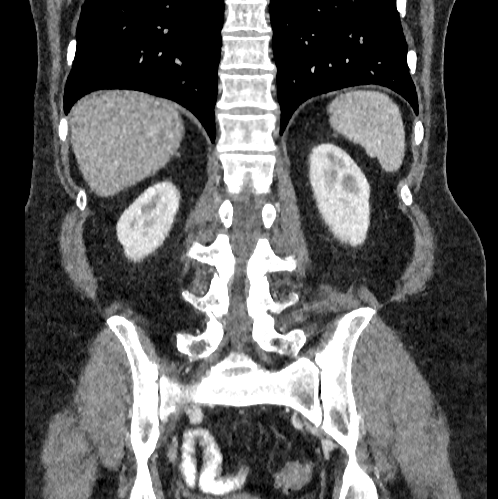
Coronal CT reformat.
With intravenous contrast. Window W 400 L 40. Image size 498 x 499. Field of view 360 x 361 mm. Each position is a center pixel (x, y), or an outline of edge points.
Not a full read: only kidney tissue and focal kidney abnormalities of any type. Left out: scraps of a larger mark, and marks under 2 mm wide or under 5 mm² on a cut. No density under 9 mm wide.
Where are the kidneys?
Right kidney tissue: outline (164, 181) (169, 181) (177, 191) (178, 207) (176, 210) (175, 219) (173, 221) (168, 235) (155, 249) (141, 258) (132, 259) (128, 256) (118, 233) (119, 218) (144, 191) (155, 184). Left kidney tissue: outline (325, 143) (330, 143) (339, 147) (349, 155) (367, 181) (370, 193) (368, 206) (369, 213) (366, 218) (368, 221) (368, 230) (359, 241) (342, 241) (342, 239) (332, 230) (330, 223) (325, 219) (318, 206) (317, 199) (314, 195) (314, 186) (311, 179) (311, 154) (318, 146).
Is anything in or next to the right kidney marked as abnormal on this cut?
No. No focal abnormality is marked in the right kidney on this image.
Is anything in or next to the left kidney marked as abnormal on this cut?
No. No focal abnormality is marked in the left kidney on this image.